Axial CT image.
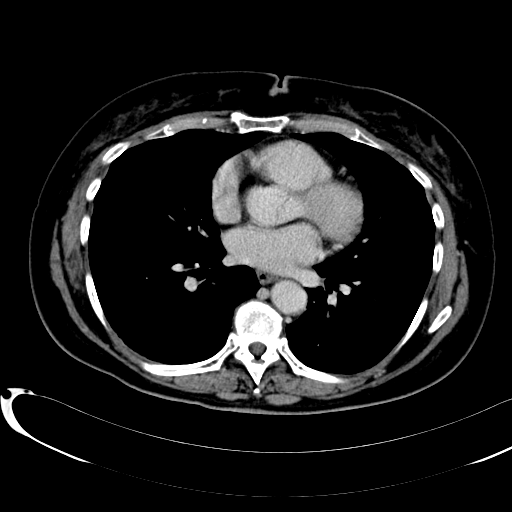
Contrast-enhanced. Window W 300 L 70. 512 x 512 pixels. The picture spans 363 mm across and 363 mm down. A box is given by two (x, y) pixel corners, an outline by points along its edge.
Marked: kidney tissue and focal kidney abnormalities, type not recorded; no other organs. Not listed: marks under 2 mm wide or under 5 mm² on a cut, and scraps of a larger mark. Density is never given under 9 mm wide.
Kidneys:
The slice lies above the level of the kidneys, by roughly 11 cm; no kidney tissue is cut.